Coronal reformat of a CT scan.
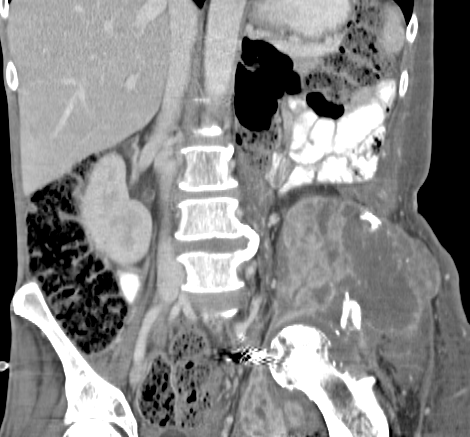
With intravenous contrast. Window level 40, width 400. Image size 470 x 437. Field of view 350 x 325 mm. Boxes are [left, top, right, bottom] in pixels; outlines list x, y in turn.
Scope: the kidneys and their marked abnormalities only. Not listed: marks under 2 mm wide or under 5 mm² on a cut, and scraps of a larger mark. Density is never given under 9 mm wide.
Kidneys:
Right kidney tissue: outline [108, 155, 117, 155, 123, 159, 123, 163, 125, 166, 126, 185, 130, 199, 132, 201, 140, 202, 152, 217, 152, 231, 150, 234, 150, 243, 148, 250, 142, 258, 132, 263, 122, 263, 111, 258, 96, 244, 84, 224, 84, 200, 86, 196, 86, 191, 89, 186, 93, 172, 99, 161]. No left kidney on this image.
No focal abnormality is marked in the right kidney on this image.